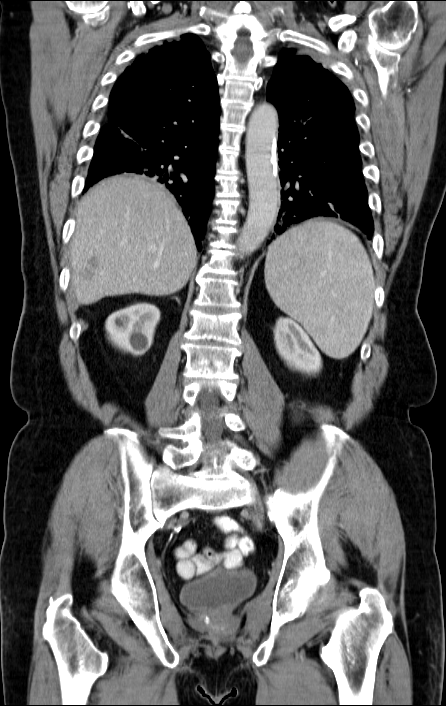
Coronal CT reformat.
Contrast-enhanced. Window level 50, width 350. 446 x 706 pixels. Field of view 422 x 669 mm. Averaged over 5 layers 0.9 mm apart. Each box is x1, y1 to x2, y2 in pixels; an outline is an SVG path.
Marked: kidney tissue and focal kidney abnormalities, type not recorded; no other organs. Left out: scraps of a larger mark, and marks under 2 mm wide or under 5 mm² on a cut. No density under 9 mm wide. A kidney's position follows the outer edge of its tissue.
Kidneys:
Right kidney tissue: outline M141 301L153 303L159 309L160 319L155 328L153 344L148 349V339L141 332L132 331L130 333L129 342L132 348L136 351H144L142 355L133 356L122 349L117 348L112 343L106 329V322L110 315L118 309L130 306L134 303Z. Left kidney tissue: outline M281 317L289 318L300 325L319 351L322 359V368L318 373L306 374L299 370L292 369L286 364L280 354L277 352L274 343V328L277 319Z.
Abnormality of the right kidney, lateral part, 0.9 x 0.8 cm, at x1=113 y1=317 x2=124 y2=328. Abnormality of the right kidney, medial part, 2.3 x 1.8 cm, at x1=128 y1=330 x2=150 y2=353; attenuation near 10 HU, lower than the kidney tissue beside it (about 120 HU).
No abnormality is recorded in the left kidney on this cut.
Summary: two marked abnormalities; the largest, on the right, measures 2.3 x 1.8 cm.